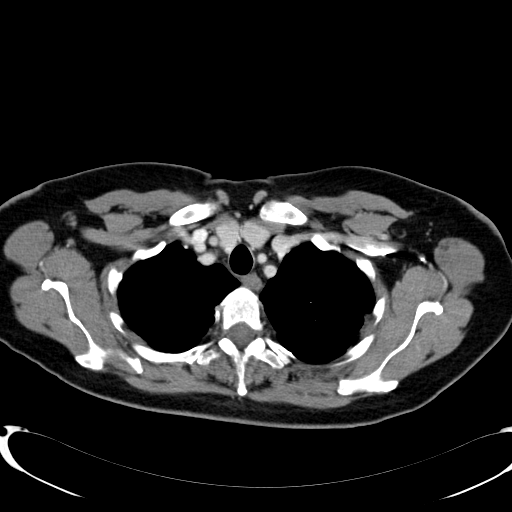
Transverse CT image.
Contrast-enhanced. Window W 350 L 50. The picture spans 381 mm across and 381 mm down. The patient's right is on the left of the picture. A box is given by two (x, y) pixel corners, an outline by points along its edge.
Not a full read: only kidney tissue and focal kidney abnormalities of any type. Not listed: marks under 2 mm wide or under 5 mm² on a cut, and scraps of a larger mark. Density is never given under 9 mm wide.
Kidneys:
This slice is about 22 cm above the level of the kidneys and shows no kidney.